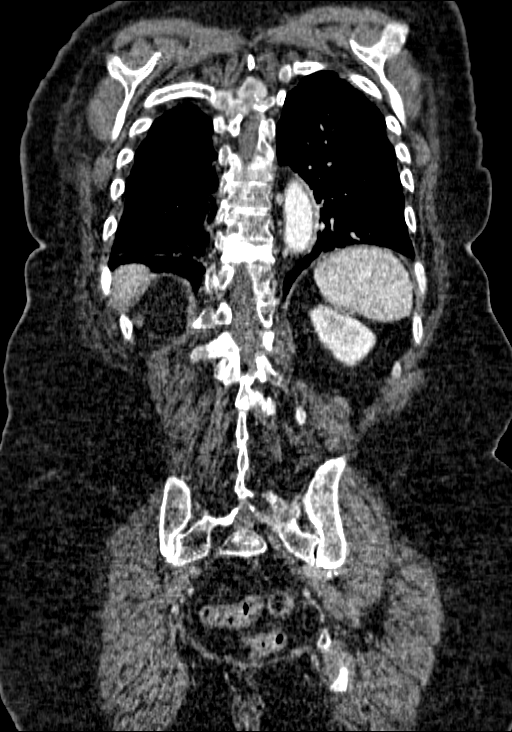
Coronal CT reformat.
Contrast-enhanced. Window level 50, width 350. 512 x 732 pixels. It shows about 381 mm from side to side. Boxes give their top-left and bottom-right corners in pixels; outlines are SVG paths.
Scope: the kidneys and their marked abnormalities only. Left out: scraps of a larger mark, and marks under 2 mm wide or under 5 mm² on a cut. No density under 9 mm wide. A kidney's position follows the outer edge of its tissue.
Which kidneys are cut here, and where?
No right kidney on this image. Left kidney tissue: outline M321 304L346 316L354 318L364 325L374 335L375 345L368 355L360 361H358L355 365H345L342 361L337 359L320 341V338L317 335L312 322V311L314 308Z.
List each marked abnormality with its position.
The left kidney shows no marked abnormality here.